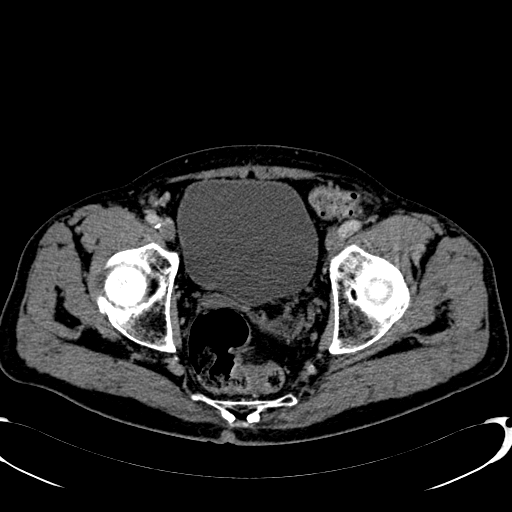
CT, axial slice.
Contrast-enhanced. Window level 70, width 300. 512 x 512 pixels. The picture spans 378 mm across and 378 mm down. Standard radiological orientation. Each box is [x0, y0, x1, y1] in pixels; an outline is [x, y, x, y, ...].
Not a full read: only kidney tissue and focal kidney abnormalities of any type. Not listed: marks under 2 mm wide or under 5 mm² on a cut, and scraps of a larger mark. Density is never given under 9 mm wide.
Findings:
The slice lies below the level of the kidneys, by about 12 cm; no kidney tissue is cut.